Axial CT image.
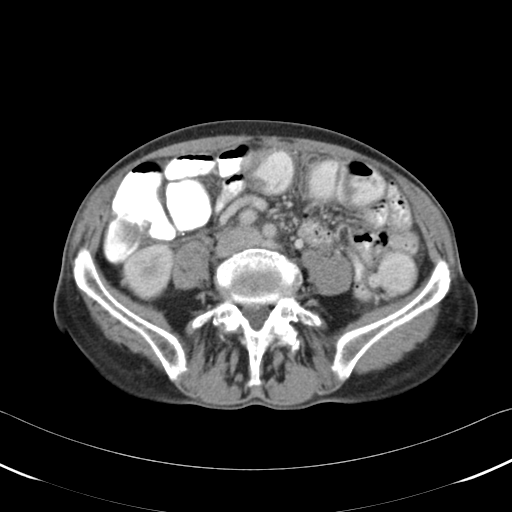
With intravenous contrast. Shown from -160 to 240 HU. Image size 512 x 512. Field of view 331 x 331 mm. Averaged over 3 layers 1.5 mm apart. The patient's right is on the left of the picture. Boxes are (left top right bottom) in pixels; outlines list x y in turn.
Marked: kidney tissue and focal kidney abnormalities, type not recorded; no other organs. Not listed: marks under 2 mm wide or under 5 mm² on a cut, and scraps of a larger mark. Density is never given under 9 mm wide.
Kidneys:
The right renal parenchyma is at (122 244 175 301), at the level of its lower third. No left kidney on this image.
No lesion is recorded in the right kidney on this cut.